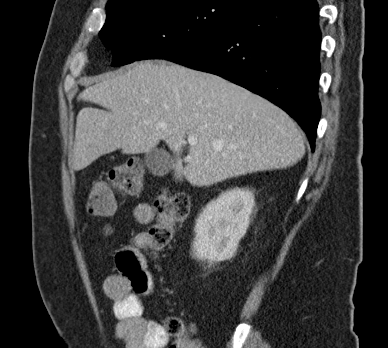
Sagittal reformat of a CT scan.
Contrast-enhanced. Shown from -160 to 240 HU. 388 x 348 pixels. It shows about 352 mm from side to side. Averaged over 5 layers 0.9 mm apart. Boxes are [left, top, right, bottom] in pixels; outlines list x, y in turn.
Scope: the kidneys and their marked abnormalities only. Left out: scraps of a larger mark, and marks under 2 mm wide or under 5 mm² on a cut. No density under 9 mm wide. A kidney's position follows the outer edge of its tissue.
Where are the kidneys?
Right kidney [190, 187, 258, 267].
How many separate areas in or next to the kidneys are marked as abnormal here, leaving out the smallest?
None.
No focal lesion is recorded in the right kidney on this cut.